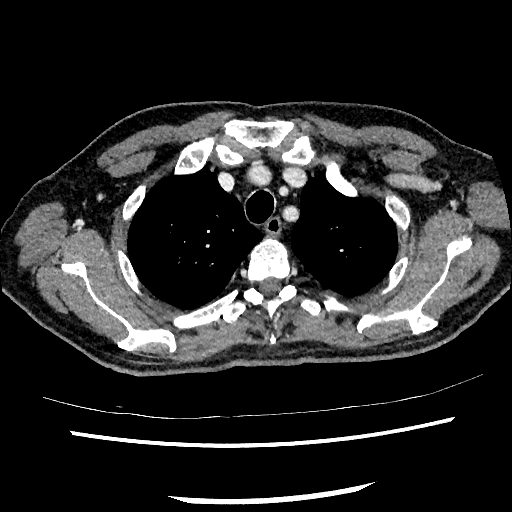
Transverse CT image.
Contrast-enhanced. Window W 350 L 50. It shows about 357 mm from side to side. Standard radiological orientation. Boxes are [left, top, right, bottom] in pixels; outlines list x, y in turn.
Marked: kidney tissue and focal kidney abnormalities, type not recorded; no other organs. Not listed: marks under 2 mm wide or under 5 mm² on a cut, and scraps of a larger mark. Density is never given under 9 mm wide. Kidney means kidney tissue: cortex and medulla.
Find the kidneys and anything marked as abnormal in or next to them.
This slice is about 22 cm above the level of the kidneys and shows no kidney.